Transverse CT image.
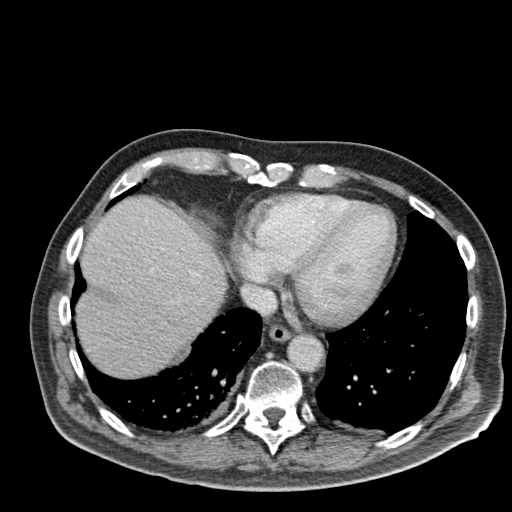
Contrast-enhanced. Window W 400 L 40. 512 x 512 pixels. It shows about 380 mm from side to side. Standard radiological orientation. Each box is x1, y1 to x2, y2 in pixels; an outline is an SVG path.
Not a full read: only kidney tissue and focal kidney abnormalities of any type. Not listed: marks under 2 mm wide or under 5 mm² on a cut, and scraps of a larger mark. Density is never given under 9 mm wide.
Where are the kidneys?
The slice lies above the level of the kidney, by roughly 7 cm; no kidney tissue is cut.
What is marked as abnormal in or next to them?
None.